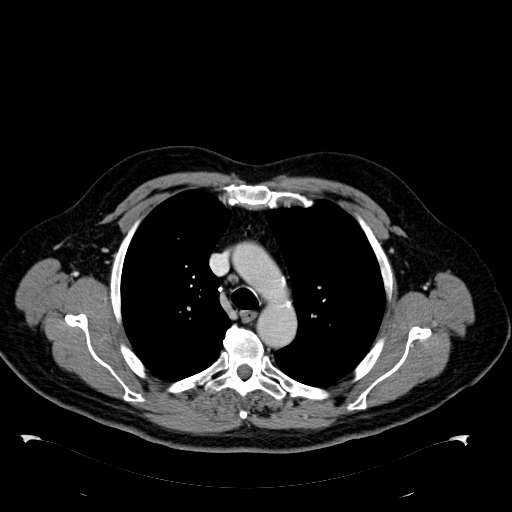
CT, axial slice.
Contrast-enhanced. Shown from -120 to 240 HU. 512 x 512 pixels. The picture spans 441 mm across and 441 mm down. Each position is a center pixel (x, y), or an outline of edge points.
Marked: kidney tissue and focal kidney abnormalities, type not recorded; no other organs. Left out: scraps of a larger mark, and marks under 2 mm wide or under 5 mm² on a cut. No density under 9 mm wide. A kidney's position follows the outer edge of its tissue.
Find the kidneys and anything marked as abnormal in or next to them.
The slice lies above the level of the kidneys, by about 17 cm; no kidney tissue is cut.